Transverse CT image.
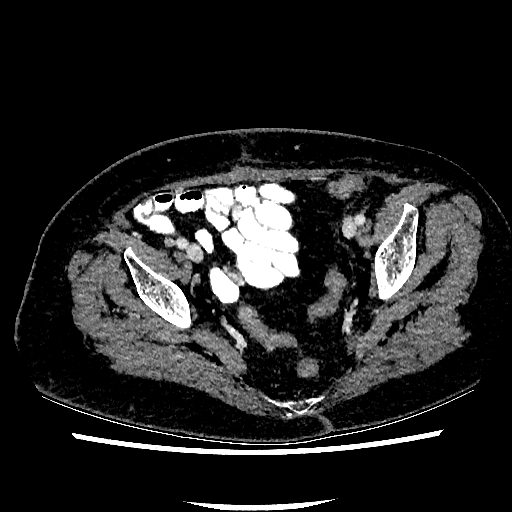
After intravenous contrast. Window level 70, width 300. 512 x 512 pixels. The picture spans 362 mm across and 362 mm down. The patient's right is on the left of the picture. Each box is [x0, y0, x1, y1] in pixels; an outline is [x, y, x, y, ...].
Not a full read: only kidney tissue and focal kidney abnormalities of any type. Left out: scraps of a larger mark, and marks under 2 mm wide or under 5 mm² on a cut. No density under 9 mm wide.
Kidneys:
This slice is about 12 cm below the level of the kidneys and shows no kidney.